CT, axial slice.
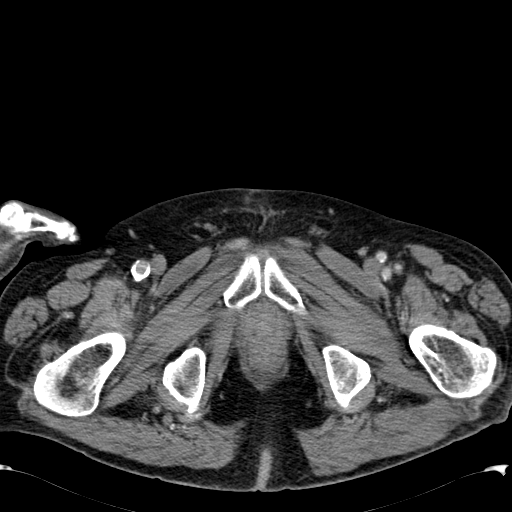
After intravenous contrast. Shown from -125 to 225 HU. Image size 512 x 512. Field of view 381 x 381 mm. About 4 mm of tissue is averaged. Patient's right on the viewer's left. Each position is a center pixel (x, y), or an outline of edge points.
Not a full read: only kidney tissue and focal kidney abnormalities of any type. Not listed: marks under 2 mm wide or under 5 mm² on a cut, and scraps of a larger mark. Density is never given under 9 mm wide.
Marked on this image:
This slice is roughly 22 cm below the level of the kidneys and shows no kidney.